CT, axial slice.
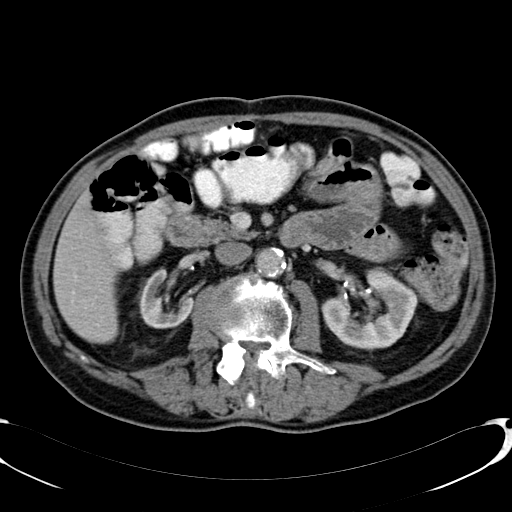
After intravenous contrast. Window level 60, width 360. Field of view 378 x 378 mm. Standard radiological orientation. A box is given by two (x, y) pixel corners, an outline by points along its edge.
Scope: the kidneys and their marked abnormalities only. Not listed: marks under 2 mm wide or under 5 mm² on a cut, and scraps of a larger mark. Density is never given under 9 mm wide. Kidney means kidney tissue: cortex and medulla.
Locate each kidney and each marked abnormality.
The right renal parenchyma is at (138, 268)-(196, 331), at the level of its mid portion. Left kidney (320, 268)-(419, 351); the slice crosses its mid portion.
No focal abnormality is marked in either kidney on this image.